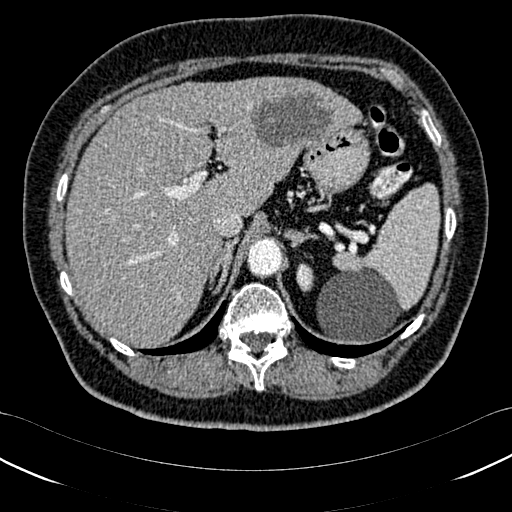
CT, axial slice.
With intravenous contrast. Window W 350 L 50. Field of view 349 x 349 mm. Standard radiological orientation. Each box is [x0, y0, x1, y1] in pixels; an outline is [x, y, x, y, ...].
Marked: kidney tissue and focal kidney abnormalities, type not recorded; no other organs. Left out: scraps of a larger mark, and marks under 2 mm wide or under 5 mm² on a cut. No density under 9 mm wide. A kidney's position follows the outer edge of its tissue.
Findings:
No right kidney on this image. Left kidney tissue: [296, 264, 315, 291].
- Abnormality of the left kidney, 58 x 50 mm, outline [362, 269, 370, 269, 381, 275, 385, 281, 392, 287, 395, 292, 398, 304, 401, 308, 400, 316, 391, 328, 388, 329, 382, 336, 376, 339, 365, 341, 339, 341, 327, 337, 319, 324, 316, 313, 318, 297, 323, 286, 333, 276, 346, 271]; separate from the kidney tissue on this cut, joined to it elsewhere; attenuation near 10 HU, close to water in density.